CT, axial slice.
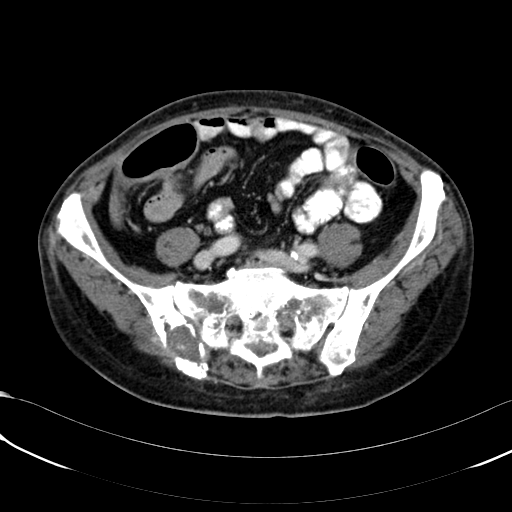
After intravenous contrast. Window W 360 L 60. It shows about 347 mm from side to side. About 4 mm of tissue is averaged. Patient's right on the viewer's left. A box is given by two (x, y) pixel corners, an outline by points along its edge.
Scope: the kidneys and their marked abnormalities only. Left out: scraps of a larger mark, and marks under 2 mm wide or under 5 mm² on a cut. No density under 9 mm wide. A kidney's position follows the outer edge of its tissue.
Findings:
The slice lies below the level of the kidneys, by about 5 cm; no kidney tissue is cut.